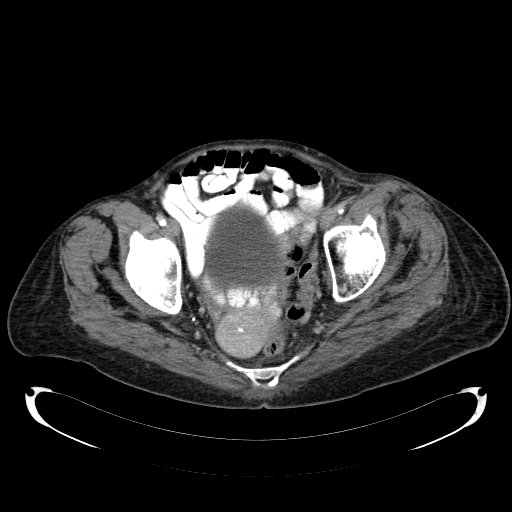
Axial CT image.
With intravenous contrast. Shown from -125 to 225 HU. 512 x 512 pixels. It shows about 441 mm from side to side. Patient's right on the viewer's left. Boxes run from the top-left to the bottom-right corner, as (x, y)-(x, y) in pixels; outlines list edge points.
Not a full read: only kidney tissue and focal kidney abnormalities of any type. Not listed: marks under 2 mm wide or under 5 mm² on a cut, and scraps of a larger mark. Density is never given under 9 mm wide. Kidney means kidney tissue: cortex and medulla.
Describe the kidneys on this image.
No kidney is on this slice, which lies about 9 cm below the level of the kidneys.